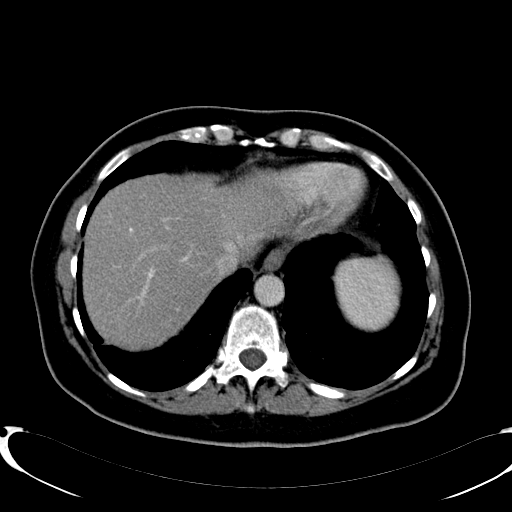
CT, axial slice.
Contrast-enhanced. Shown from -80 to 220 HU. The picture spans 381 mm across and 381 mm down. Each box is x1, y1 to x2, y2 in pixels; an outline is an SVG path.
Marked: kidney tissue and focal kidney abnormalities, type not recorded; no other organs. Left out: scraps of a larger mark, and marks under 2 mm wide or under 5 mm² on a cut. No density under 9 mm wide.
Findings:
The slice lies above the level of the kidneys, by about 4 cm; no kidney tissue is cut.